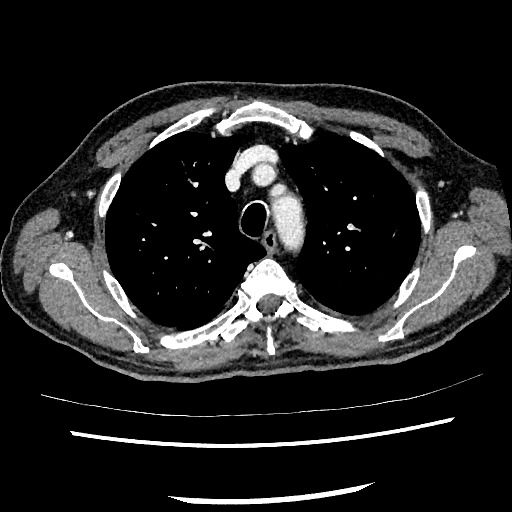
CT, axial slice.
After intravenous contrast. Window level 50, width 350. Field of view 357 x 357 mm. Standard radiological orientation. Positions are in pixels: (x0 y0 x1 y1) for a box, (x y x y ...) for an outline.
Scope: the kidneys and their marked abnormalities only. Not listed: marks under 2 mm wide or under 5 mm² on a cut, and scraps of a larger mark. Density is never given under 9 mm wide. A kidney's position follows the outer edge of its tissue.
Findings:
No kidney is on this slice, which lies about 19 cm above the level of the kidneys.